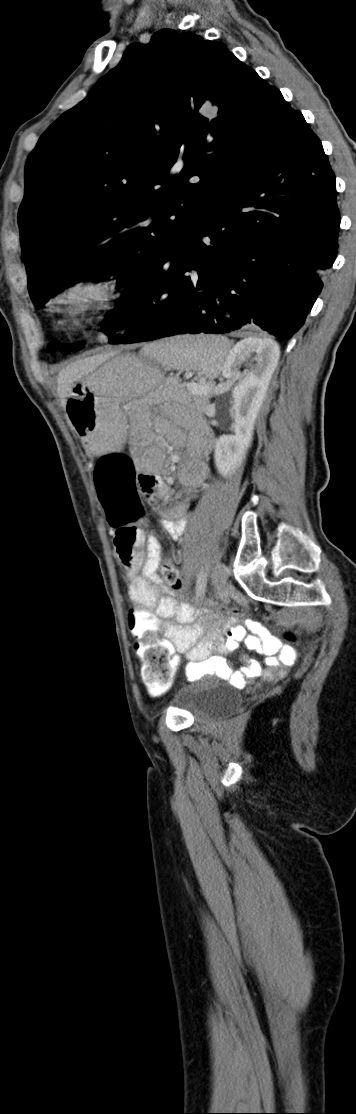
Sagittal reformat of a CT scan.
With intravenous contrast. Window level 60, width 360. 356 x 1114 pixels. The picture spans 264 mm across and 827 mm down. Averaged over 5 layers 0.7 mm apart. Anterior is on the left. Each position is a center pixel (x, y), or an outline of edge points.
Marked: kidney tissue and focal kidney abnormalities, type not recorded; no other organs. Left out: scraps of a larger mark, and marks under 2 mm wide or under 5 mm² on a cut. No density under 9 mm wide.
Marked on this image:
Left kidney tissue: outline (251, 338) (266, 338) (272, 341) (281, 350) (279, 365) (263, 402) (259, 418) (254, 428) (251, 443) (247, 449) (241, 464) (232, 472) (222, 473) (216, 467) (215, 445) (220, 437) (229, 433) (232, 434) (234, 432) (235, 424) (234, 403) (231, 389) (233, 382) (230, 380) (224, 380) (222, 373) (224, 364) (233, 347) (239, 341).
No focal abnormality is marked in the left kidney on this image.